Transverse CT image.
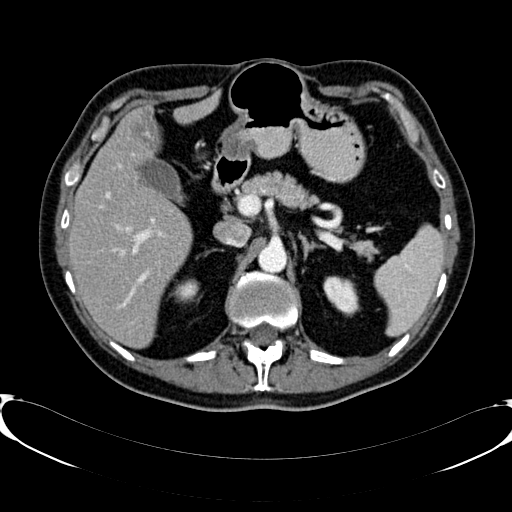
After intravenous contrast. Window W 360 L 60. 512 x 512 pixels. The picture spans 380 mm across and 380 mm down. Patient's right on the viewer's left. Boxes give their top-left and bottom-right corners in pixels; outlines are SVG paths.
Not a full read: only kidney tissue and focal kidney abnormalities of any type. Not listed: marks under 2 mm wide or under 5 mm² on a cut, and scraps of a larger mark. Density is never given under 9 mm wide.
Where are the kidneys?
Right kidney x1=174 y1=278 x2=200 y2=301; the slice crosses its upper third. Left kidney x1=321 y1=274 x2=360 y2=316; the slice crosses its upper third.
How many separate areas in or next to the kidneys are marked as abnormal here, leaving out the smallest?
None.
No lesion is recorded in either kidney on this cut.